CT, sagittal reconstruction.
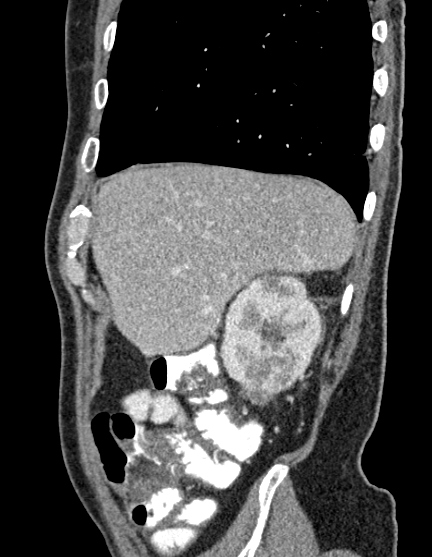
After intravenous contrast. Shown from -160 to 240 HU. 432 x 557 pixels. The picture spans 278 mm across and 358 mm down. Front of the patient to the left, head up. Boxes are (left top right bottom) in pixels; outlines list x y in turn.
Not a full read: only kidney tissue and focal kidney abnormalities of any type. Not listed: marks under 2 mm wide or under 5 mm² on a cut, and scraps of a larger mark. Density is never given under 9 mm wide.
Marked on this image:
Right kidney tissue: in two parts, outline (267 276 295 276 305 287 307 300 316 306 317 311 321 317 321 337 312 353 312 358 305 365 300 375 292 383 286 384 290 378 289 373 292 371 292 365 294 365 297 363 288 358 284 358 275 362 275 359 272 357 267 360 250 361 248 363 245 375 248 379 253 380 253 388 245 389 241 383 229 373 226 366 224 357 224 345 226 340 225 320 231 305 240 292 250 282) and outline (274 366 281 368 281 373 277 375 278 378 275 382 277 384 285 385 284 388 280 388 278 386 277 387 267 387 265 384 265 380 269 375 269 373 266 369 269 369).
40 mm focal lesion of the right kidney, outline (271 357 276 358 276 362 283 358 289 358 297 362 292 366 292 372 287 374 290 375 289 381 286 383 287 385 275 383 277 374 281 372 281 369 279 367 275 366 265 370 265 371 269 372 268 379 265 381 266 385 268 387 278 386 284 388 282 391 276 392 274 397 266 403 251 403 247 398 247 394 242 393 243 389 251 389 253 387 253 381 251 379 247 379 245 376 245 370 248 365 248 362 261 361); attenuation near 75 HU, lower than the kidney tissue beside it (about 135 HU).